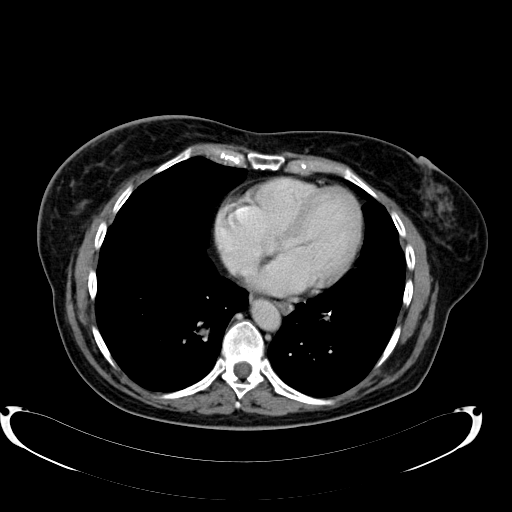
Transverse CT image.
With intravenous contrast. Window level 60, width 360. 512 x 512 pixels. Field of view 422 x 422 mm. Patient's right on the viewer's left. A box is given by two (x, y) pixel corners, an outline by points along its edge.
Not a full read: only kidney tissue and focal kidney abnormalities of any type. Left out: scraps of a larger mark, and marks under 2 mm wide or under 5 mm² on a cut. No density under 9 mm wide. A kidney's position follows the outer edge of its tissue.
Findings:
No kidney is on this slice, which lies about 7 cm above the level of the kidneys.